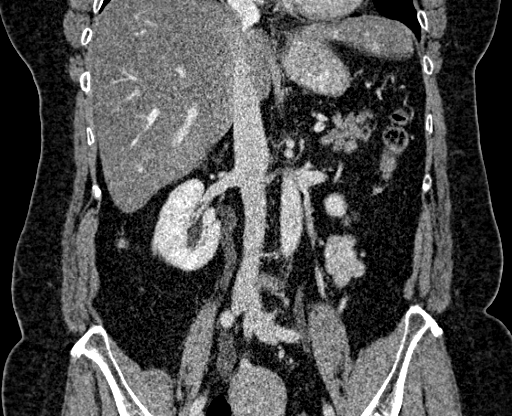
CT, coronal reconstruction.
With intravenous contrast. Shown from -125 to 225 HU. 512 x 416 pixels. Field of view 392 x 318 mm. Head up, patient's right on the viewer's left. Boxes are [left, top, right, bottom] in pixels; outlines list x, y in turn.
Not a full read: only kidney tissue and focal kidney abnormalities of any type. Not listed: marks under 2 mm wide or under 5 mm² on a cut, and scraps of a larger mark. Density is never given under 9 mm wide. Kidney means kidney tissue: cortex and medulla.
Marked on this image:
Right kidney [152, 178, 223, 273]. The left renal parenchyma is at [323, 193, 348, 217].
No focal abnormality is recorded in either kidney on this cut.